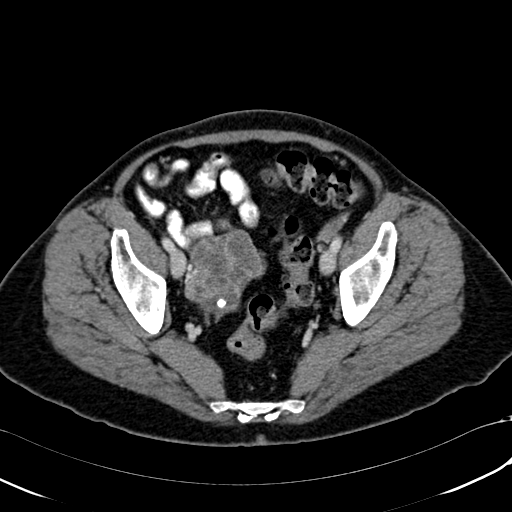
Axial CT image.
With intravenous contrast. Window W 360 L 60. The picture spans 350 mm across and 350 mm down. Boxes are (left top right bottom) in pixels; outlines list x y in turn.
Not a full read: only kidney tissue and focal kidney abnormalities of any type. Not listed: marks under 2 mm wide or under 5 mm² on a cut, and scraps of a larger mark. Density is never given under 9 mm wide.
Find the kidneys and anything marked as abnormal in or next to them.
The slice lies below the level of the kidneys, by about 11 cm; no kidney tissue is cut.